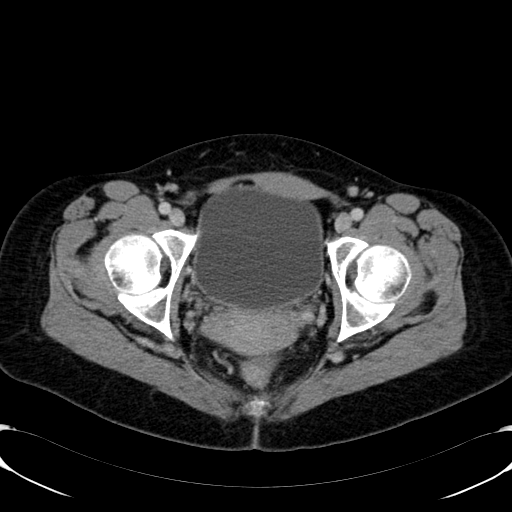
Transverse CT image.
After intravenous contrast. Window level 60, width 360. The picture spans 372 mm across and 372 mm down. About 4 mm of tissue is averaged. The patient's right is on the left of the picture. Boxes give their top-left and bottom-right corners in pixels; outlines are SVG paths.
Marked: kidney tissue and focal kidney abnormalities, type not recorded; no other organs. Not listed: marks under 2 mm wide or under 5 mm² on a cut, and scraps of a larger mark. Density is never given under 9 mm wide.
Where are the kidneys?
No kidney is on this slice, which lies roughly 15 cm below the level of the kidneys.
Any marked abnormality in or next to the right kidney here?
No.
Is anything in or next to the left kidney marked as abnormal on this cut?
No.